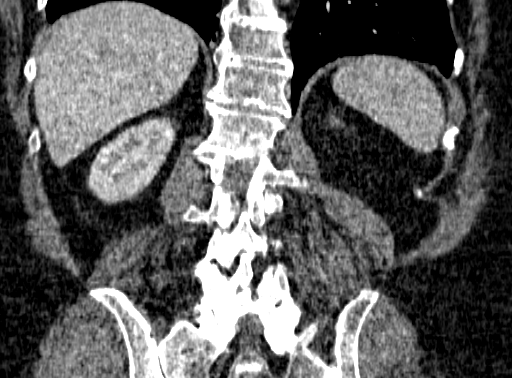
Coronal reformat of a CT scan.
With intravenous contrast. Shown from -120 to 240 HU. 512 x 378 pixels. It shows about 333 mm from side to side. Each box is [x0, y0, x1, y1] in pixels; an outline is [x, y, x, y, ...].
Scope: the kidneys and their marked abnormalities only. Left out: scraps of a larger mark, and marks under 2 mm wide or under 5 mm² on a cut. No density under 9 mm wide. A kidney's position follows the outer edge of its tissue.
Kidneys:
Right kidney tissue: [87, 116, 176, 203]. No left kidney on this image.
No focal abnormality is marked in the right kidney on this image.